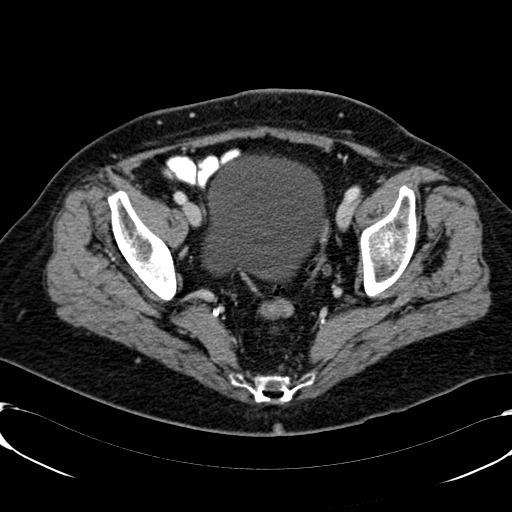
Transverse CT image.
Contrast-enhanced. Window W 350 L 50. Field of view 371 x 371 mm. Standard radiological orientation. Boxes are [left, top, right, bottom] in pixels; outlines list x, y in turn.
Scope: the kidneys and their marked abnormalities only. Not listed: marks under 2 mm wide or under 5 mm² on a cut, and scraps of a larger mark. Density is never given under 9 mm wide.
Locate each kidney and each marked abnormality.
The slice lies below the level of the kidneys, by about 12 cm; no kidney tissue is cut.